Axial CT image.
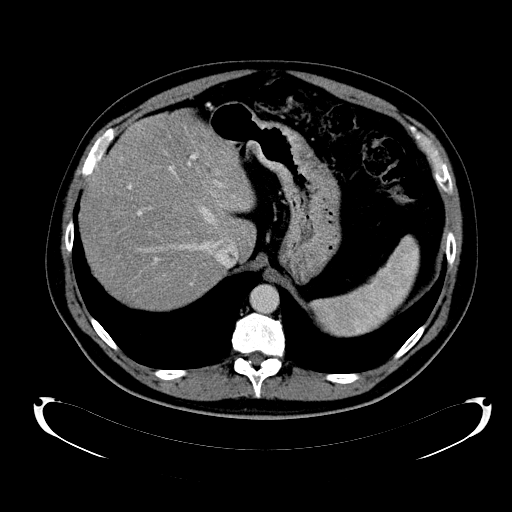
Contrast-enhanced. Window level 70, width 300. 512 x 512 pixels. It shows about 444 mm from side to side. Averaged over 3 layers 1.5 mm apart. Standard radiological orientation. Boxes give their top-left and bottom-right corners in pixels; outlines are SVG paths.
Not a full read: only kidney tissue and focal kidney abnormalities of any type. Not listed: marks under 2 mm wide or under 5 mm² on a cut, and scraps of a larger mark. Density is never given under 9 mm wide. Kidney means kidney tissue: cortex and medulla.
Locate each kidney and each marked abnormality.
No kidney is on this slice, which lies about 4 cm above the level of the kidneys.